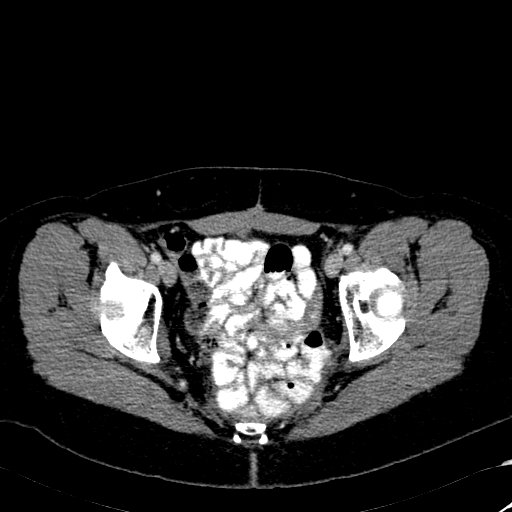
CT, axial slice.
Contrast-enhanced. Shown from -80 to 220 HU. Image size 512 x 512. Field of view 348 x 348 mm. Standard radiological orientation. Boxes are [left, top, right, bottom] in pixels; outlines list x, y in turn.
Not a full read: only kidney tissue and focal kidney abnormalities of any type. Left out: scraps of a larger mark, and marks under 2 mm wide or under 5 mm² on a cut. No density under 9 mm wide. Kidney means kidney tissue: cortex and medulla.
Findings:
The slice lies below the level of the kidneys, by about 12 cm; no kidney tissue is cut.